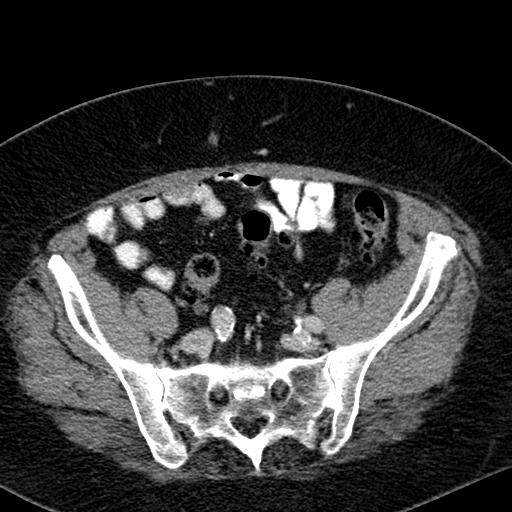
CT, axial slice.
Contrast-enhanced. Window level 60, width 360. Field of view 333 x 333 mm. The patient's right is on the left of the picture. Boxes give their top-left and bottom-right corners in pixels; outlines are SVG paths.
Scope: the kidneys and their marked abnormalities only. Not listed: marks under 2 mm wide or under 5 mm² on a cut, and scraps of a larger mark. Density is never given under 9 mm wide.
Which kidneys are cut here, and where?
This slice is roughly 8 cm below the level of the kidneys and shows no kidney.
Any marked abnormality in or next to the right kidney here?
No.
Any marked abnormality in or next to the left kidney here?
No.